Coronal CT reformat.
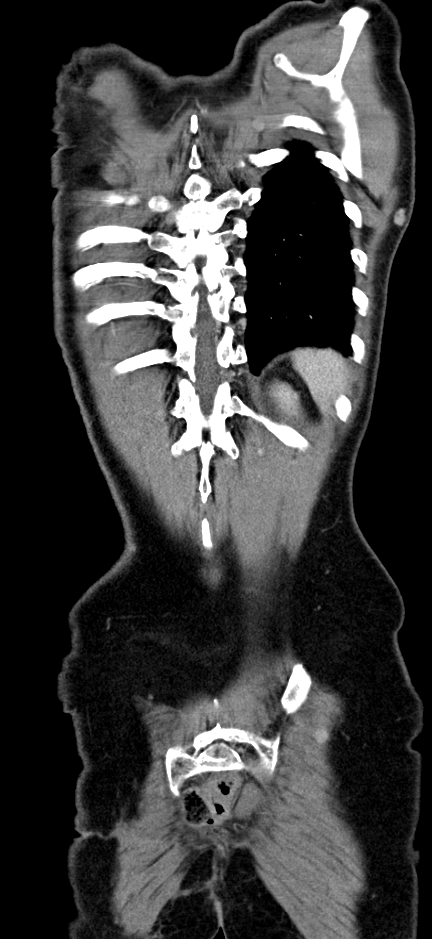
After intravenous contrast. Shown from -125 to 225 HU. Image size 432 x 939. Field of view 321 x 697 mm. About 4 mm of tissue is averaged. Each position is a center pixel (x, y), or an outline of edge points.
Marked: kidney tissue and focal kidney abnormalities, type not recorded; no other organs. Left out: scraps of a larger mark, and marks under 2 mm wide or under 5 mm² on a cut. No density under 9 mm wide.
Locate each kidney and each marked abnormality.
No right kidney on this image. Left kidney tissue: outline (277, 384) (284, 384) (289, 387) (296, 395) (298, 398) (298, 412) (284, 411) (280, 407) (276, 399) (273, 396) (273, 389).
No focal abnormality is marked in the left kidney on this image.